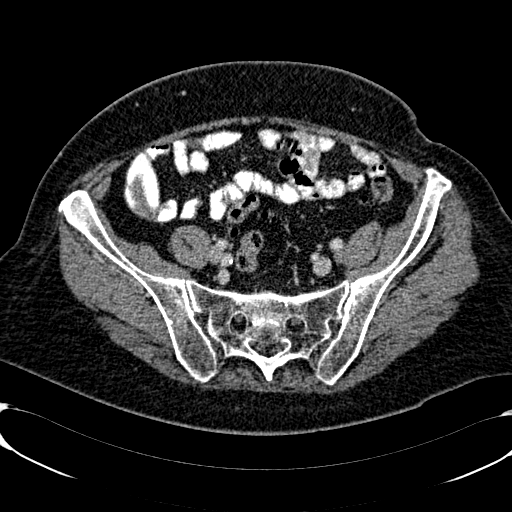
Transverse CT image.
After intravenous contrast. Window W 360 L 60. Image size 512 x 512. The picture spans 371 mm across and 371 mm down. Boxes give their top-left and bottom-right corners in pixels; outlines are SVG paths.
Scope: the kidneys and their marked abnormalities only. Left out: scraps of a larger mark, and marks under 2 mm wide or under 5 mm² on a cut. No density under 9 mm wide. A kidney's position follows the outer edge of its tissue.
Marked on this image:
The slice lies below the level of the kidneys, by roughly 8 cm; no kidney tissue is cut.